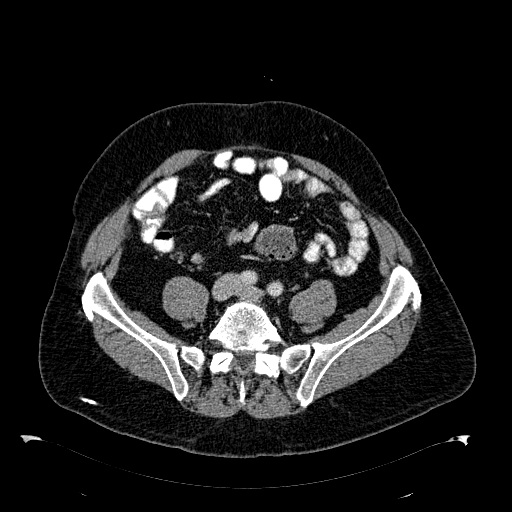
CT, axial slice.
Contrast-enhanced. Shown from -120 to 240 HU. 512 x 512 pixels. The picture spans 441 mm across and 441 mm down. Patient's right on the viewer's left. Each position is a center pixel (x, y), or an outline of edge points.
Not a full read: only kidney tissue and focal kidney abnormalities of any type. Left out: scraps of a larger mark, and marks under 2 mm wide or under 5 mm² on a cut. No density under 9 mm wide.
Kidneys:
This slice is about 7 cm below the level of the kidneys and shows no kidney.